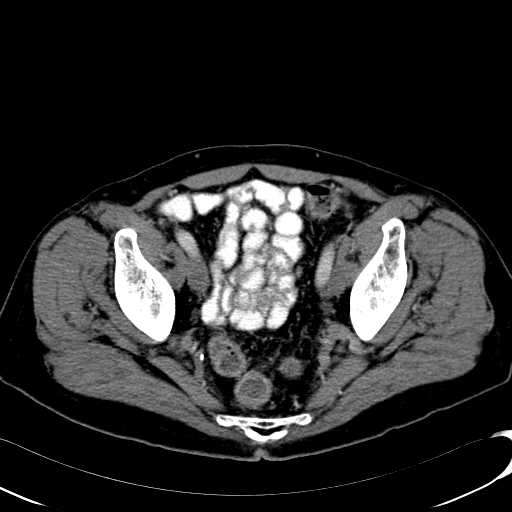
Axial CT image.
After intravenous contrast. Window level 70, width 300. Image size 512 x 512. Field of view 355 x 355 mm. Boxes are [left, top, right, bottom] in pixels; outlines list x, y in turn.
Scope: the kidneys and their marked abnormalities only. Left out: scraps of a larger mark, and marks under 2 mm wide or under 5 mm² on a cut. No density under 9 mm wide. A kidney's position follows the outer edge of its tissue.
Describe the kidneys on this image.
No kidney is on this slice, which lies about 12 cm below the level of the kidneys.